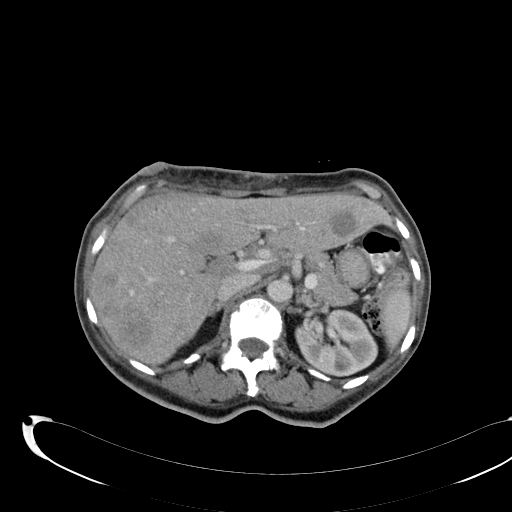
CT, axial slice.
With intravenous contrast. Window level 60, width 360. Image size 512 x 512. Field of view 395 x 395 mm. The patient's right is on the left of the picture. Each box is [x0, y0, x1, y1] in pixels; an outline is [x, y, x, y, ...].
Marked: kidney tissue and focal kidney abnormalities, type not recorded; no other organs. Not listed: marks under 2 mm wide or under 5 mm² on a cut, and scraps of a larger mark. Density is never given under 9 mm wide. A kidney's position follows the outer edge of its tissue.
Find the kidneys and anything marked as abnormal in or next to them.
No right kidney on this image. Left kidney tissue: outline [332, 310, 348, 311, 360, 318, 376, 343, 377, 355, 374, 359, 374, 362, 357, 372, 347, 375, 335, 376, 332, 374, 327, 374, 322, 371, 319, 371, 307, 361, 307, 359, 297, 345, 294, 334, 298, 327, 303, 326, 310, 331, 318, 339, 319, 342, 327, 349, 332, 351, 335, 351, 343, 348, 344, 349, 348, 345, 347, 336, 340, 331, 337, 331, 335, 328, 330, 327, 328, 322, 328, 316, 332, 312], at the level of its mid portion.
[{"finding": "abnormality", "kidney": "left", "site": "posterior part", "size": "0.8 x 0.5 cm", "location": "[334, 361, 347, 372]"}]